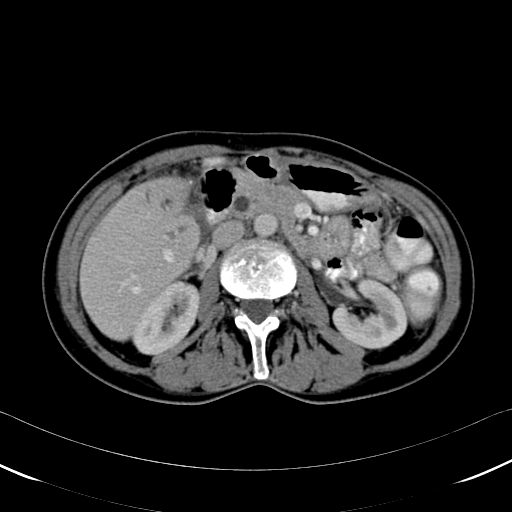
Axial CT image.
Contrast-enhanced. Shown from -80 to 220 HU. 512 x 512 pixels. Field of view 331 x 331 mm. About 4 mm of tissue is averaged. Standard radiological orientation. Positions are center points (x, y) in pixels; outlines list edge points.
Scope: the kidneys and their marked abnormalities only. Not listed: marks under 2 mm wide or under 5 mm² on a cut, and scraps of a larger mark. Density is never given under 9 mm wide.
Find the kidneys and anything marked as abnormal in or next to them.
Right kidney tissue: outline (176, 282) (187, 283) (188, 285) (195, 286) (198, 289) (198, 296) (200, 297) (200, 303) (198, 304) (198, 316) (196, 317) (192, 328) (189, 330) (189, 333) (178, 345) (174, 346) (173, 348) (168, 348) (167, 350) (162, 351) (159, 354) (142, 354) (136, 348) (135, 343) (133, 342) (133, 329) (135, 328) (136, 320) (139, 318) (142, 311) (147, 307) (148, 303) (155, 298) (162, 288) (165, 288) (170, 283), at the level of its upper pole. Left kidney tissue: outline (360, 278) (375, 280) (385, 285) (400, 300) (406, 311) (407, 325) (404, 333) (388, 346) (380, 349) (364, 349) (359, 345) (354, 344) (337, 330) (332, 321) (332, 313) (337, 305) (345, 306) (360, 319) (362, 317) (366, 318) (371, 313) (370, 303) (360, 295) (357, 288) (357, 281), at the level of its interpolar region.
No focal abnormality is marked in either kidney on this image.